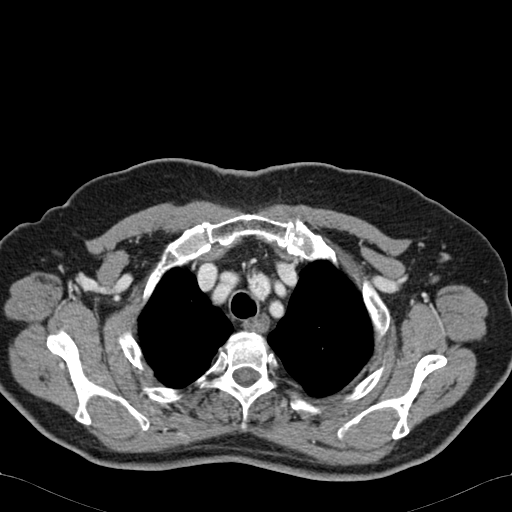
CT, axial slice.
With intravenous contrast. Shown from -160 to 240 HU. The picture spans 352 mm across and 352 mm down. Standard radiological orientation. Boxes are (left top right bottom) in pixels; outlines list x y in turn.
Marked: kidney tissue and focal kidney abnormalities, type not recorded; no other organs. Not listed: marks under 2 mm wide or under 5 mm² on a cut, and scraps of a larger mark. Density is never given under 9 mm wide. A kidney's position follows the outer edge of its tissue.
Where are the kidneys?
The slice lies above the level of the kidney, by roughly 23 cm; no kidney tissue is cut.
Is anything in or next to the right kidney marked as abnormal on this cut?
No.
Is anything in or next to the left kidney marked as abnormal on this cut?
No.